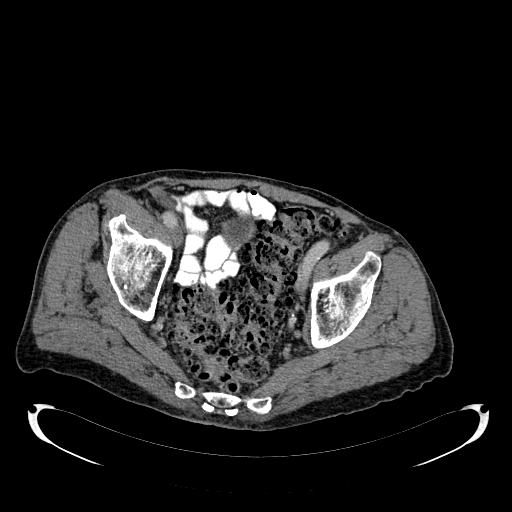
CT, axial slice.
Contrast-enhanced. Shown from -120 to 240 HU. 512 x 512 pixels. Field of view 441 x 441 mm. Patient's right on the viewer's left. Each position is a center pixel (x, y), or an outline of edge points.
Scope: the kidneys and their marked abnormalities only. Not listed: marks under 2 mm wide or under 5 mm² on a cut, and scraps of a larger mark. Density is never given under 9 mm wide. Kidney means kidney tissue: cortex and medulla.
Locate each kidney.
The slice lies below the level of the kidneys, by about 9 cm; no kidney tissue is cut.
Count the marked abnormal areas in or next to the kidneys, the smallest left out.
None.